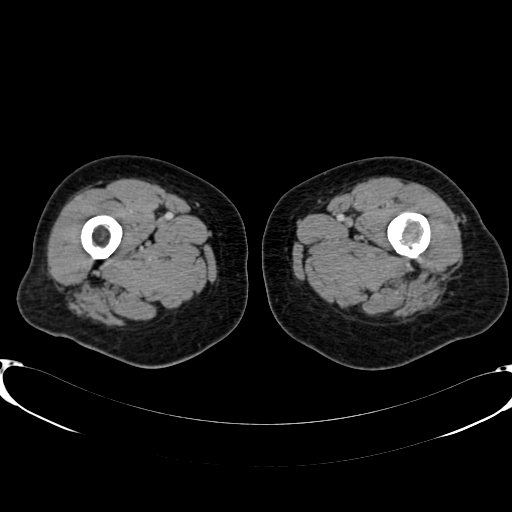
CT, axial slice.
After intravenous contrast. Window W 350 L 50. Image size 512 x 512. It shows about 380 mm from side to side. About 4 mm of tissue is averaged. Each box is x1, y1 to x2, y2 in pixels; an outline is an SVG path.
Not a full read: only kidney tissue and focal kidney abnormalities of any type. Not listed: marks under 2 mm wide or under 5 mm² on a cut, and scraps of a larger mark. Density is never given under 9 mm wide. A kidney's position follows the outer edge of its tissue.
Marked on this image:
The slice lies below the level of the kidneys, by about 27 cm; no kidney tissue is cut.